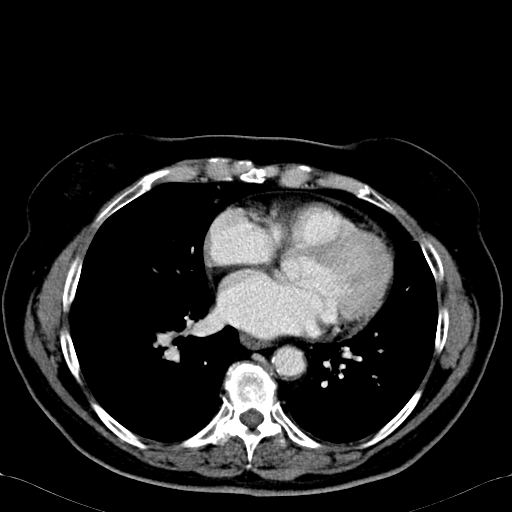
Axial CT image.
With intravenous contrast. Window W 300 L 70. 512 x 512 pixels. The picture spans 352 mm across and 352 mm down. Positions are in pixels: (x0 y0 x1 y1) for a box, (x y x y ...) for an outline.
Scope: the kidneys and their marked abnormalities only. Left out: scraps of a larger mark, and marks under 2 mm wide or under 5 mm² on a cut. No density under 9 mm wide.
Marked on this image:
No kidney is on this slice, which lies about 11 cm above the level of the kidney.